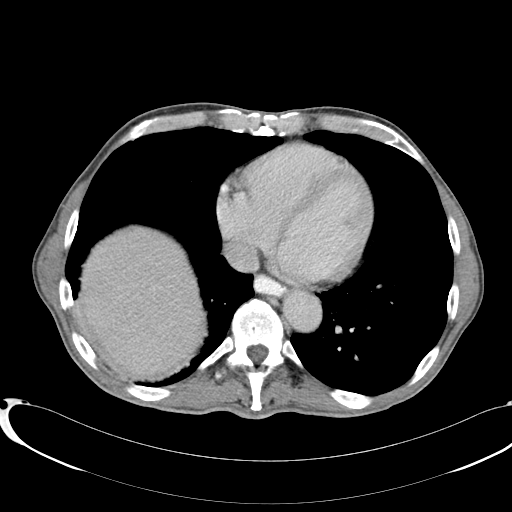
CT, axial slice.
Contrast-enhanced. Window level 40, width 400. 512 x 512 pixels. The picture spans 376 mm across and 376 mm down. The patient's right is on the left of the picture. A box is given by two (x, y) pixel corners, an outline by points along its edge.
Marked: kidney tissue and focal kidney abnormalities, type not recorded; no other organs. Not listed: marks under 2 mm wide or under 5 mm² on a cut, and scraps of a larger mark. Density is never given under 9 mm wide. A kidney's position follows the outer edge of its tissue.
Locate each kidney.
The slice lies above the level of the kidneys, by roughly 6 cm; no kidney tissue is cut.
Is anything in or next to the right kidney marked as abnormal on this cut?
No.
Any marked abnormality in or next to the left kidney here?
No.